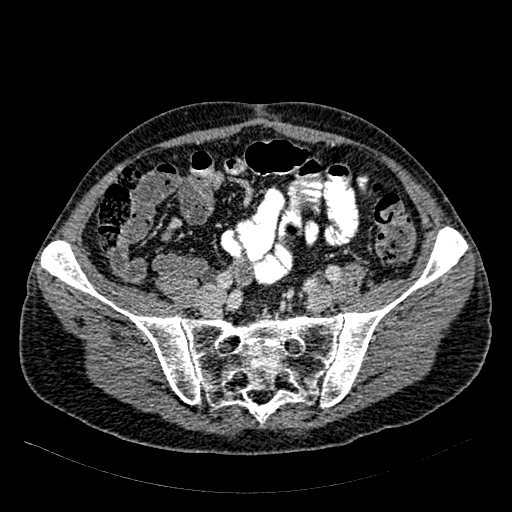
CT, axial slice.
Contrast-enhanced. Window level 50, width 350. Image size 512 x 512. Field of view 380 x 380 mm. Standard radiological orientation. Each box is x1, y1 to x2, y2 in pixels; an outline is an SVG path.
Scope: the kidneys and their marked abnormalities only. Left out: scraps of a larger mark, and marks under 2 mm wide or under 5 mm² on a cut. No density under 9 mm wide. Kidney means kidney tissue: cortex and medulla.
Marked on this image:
This slice is about 7 cm below the level of the kidneys and shows no kidney.